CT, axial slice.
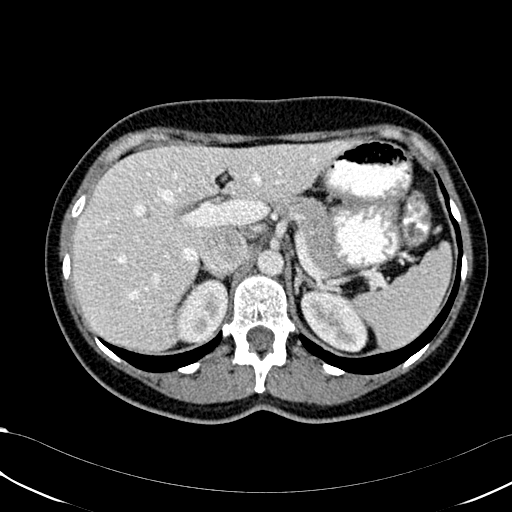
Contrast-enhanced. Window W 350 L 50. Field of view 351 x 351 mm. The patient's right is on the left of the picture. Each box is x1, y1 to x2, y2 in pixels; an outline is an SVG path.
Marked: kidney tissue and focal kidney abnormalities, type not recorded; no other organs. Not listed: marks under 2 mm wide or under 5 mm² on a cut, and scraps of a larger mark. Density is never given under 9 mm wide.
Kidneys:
Right kidney tissue: outline M213 280L221 282L223 284L224 289L227 290V311L225 317L218 329L211 336L196 342L184 339L181 336L177 326V317L179 311L189 294L196 287L207 281Z, at the level of its upper pole. Left kidney tissue: outline M309 292H327L333 295L347 298L352 304L354 310L363 320L368 331V339L366 345L359 351L352 352L334 348L323 342L316 335L302 315L301 299L304 295Z, cut through its upper pole.
No focal lesion is recorded in either kidney on this cut.